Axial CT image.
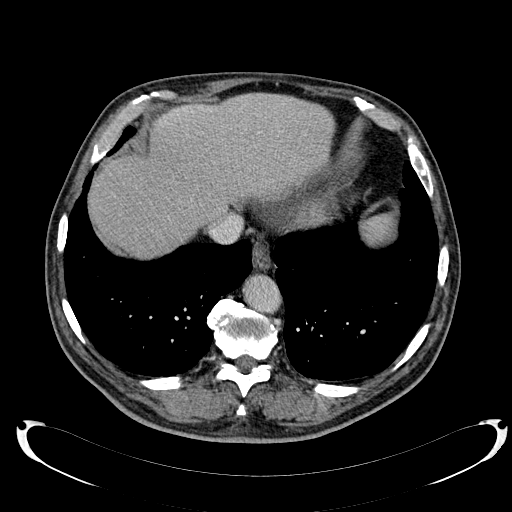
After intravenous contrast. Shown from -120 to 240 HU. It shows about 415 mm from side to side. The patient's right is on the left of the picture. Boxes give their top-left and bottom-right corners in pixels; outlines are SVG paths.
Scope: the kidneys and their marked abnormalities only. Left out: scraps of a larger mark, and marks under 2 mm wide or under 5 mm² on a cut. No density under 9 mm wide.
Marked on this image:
This slice is about 7 cm above the level of the kidneys and shows no kidney.